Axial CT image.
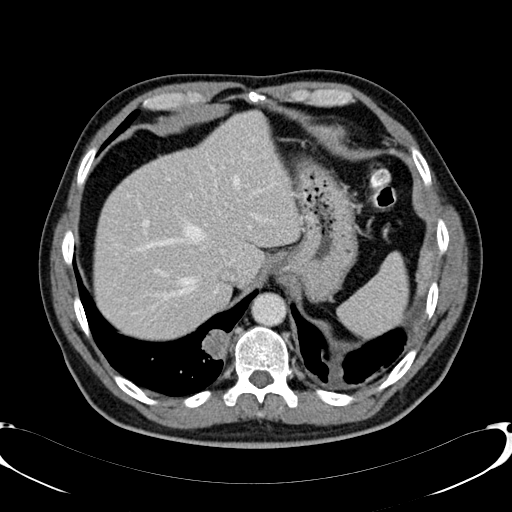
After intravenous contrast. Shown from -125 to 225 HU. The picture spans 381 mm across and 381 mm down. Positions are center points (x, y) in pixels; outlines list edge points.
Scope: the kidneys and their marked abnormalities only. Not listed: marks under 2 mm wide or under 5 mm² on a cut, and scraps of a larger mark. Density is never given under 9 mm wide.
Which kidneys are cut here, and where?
No kidney is on this slice, which lies roughly 5 cm above the level of the kidneys.
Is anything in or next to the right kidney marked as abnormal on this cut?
No.
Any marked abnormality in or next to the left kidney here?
No.